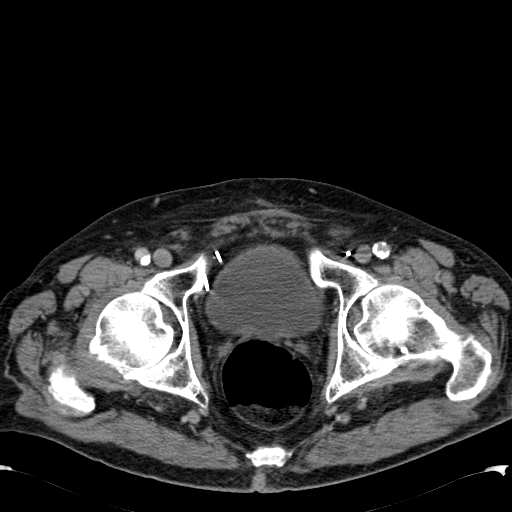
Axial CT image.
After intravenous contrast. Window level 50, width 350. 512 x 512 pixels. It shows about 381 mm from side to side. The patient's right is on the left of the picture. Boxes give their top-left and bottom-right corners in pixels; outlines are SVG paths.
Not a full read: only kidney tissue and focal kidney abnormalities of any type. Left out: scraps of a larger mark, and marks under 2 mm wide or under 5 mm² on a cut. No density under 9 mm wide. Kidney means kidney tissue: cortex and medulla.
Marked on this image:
This slice is roughly 19 cm below the level of the kidneys and shows no kidney.